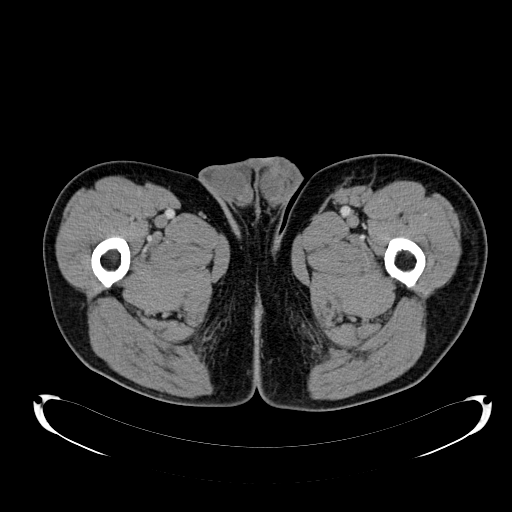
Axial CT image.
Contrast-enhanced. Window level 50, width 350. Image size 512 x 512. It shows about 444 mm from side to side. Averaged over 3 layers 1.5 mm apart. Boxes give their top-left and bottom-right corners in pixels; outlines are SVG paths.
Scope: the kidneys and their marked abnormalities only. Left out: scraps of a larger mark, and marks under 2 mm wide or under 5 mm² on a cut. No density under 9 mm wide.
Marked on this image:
This slice is roughly 26 cm below the level of the kidneys and shows no kidney.